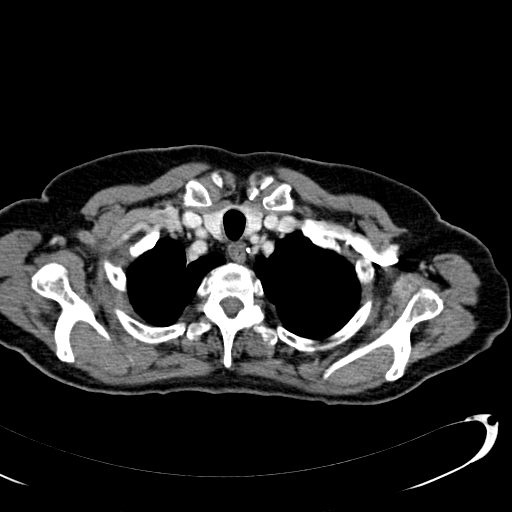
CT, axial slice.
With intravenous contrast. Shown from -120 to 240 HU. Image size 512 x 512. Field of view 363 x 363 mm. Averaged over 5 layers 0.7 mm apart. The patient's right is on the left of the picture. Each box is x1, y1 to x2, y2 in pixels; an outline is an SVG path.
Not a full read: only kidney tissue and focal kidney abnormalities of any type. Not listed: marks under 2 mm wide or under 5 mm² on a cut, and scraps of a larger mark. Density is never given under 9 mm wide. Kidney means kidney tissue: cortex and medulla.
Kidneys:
This slice is roughly 24 cm above the level of the kidneys and shows no kidney.